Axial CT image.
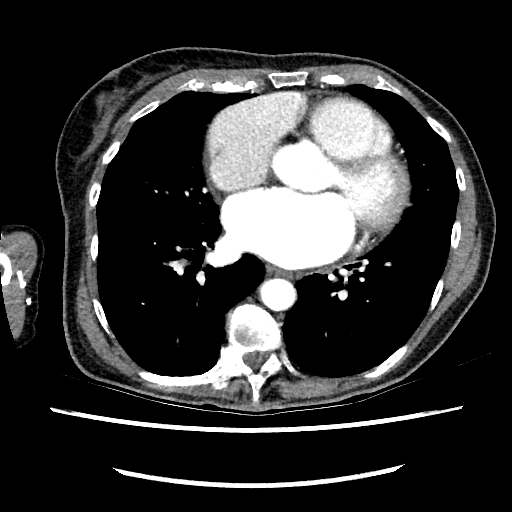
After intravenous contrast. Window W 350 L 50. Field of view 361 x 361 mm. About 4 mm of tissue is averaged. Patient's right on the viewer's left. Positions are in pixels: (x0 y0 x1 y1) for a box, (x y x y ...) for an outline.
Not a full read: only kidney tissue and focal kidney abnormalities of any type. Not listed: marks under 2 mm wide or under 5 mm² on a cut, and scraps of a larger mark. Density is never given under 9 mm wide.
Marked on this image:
This slice is about 6 cm above the level of the kidneys and shows no kidney.